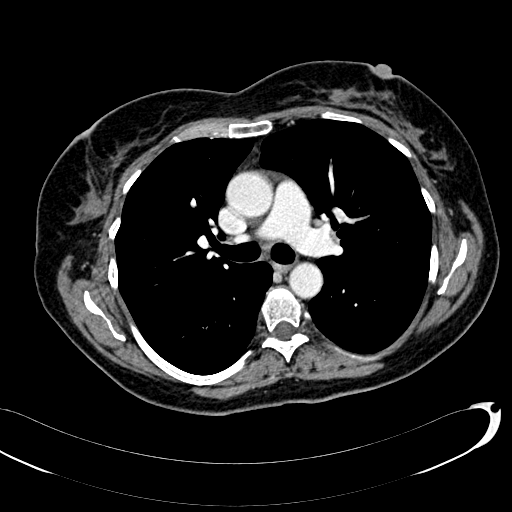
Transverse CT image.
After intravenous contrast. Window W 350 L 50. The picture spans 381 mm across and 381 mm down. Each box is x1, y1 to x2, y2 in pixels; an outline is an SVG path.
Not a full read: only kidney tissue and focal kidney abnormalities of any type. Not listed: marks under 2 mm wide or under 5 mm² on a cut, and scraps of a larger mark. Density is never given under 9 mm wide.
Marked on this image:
The slice lies above the level of the kidneys, by about 17 cm; no kidney tissue is cut.